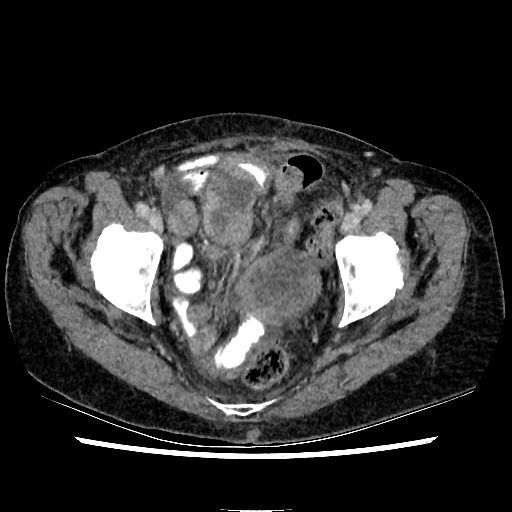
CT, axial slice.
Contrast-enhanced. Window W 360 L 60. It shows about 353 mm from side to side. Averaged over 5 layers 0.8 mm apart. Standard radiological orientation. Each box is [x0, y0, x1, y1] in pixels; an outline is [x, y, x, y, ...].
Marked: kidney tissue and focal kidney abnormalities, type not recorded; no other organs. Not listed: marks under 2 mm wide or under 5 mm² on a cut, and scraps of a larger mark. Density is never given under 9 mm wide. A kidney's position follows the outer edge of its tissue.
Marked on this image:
The slice lies below the level of the kidneys, by roughly 13 cm; no kidney tissue is cut.